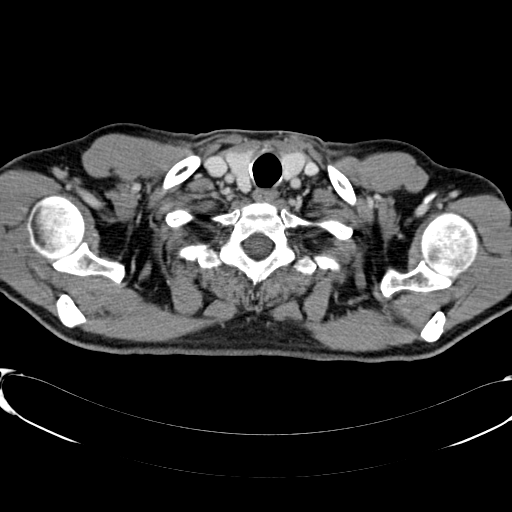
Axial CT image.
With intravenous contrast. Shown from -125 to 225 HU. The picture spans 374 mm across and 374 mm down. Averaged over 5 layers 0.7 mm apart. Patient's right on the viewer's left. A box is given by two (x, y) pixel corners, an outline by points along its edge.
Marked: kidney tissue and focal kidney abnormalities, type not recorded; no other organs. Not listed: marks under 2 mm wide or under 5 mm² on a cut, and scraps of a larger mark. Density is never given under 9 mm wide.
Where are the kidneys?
The slice lies above the level of the kidneys, by roughly 26 cm; no kidney tissue is cut.
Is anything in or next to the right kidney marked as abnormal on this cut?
No.
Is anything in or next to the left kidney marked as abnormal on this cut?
No.